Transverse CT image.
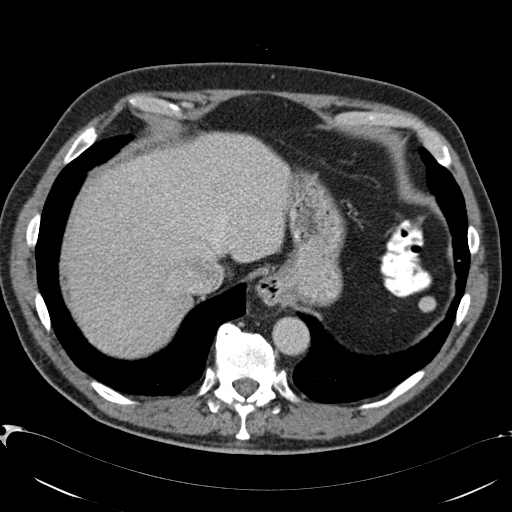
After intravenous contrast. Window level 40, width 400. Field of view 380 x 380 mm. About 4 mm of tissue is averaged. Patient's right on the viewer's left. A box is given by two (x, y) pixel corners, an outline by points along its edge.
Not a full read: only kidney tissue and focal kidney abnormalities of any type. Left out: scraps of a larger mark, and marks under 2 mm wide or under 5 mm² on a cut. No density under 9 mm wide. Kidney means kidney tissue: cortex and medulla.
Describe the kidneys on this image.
No kidney is on this slice, which lies about 5 cm above the level of the kidney.